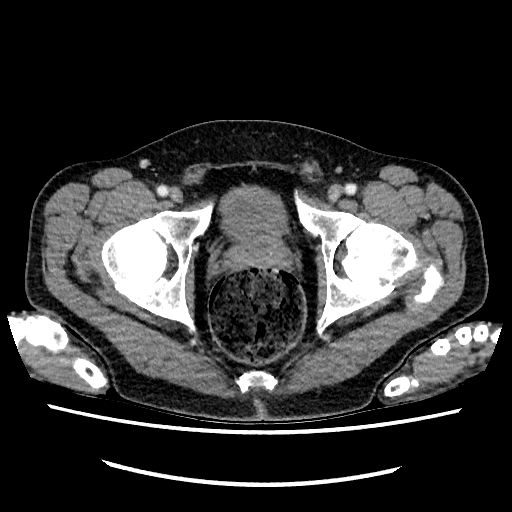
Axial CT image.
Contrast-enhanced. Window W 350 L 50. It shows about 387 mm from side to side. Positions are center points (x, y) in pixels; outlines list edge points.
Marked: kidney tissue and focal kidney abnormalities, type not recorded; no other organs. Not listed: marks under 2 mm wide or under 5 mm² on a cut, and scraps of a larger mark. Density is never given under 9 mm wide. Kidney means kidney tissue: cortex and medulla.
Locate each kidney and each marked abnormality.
No kidney is on this slice, which lies roughly 18 cm below the level of the kidney.